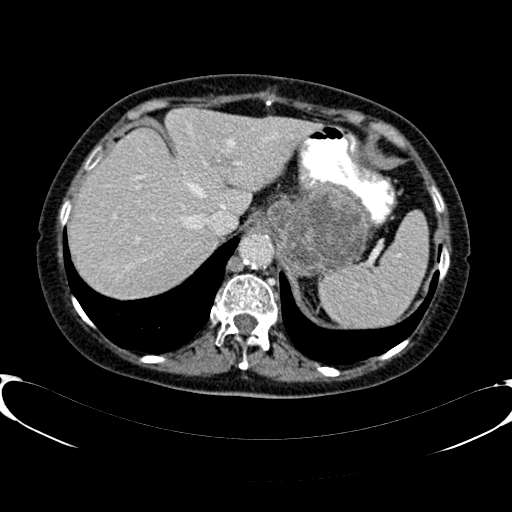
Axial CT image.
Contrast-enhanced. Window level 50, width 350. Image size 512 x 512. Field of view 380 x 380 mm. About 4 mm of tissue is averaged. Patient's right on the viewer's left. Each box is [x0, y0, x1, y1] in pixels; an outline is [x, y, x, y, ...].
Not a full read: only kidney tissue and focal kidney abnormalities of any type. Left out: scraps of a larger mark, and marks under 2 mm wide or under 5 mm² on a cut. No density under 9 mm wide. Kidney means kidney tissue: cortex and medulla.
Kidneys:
This slice is roughly 6 cm above the level of the kidney and shows no kidney.